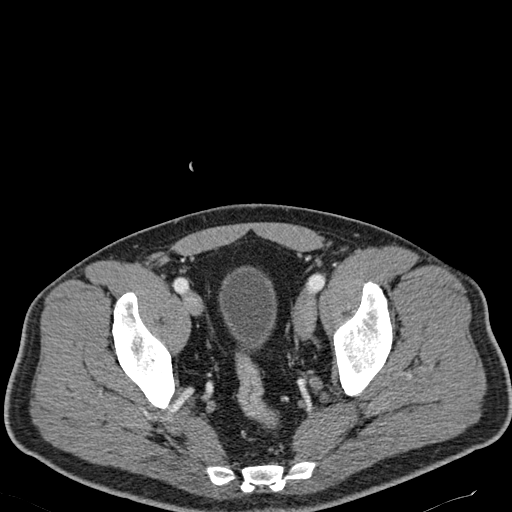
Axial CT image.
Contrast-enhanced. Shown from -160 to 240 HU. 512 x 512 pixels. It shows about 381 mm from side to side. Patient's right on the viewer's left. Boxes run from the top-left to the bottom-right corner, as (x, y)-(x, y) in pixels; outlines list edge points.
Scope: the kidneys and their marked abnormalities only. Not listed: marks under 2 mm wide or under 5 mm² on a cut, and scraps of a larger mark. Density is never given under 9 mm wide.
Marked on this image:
This slice is about 15 cm below the level of the kidneys and shows no kidney.